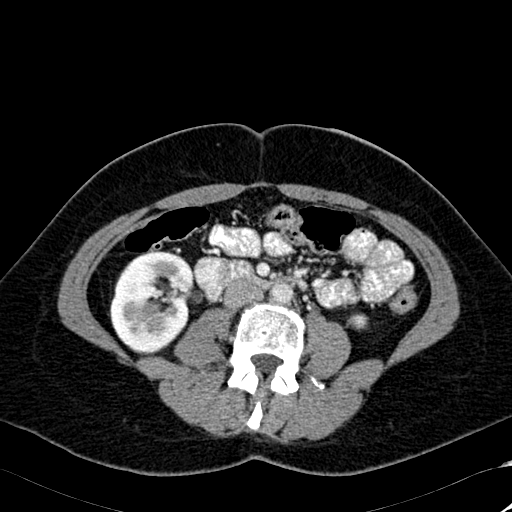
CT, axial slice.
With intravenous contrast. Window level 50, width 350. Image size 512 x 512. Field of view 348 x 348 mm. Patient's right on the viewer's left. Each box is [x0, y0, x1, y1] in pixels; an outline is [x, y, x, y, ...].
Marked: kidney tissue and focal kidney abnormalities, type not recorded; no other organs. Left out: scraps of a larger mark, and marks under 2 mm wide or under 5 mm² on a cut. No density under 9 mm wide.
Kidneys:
Right kidney tissue: [109, 251, 195, 355], at the level of its interpolar region. Left kidney [349, 313, 369, 331].
No focal abnormality is marked in either kidney on this image.